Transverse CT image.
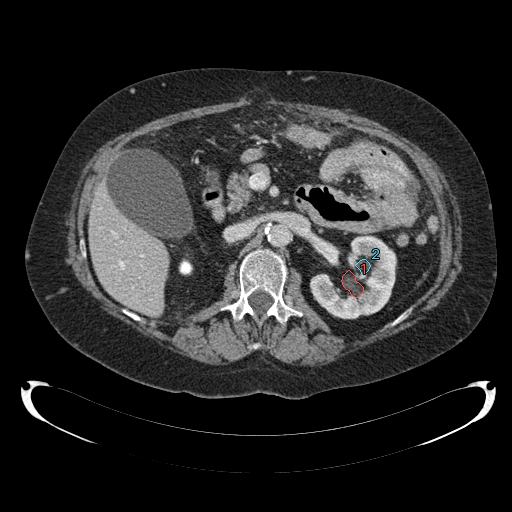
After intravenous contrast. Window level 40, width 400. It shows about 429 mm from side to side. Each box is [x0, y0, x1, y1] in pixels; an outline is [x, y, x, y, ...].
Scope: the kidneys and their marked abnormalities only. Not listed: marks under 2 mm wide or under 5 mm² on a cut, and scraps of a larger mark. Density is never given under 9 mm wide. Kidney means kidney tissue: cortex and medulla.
The right renal fossa holds no kidney. Left kidney tissue: outline [359, 236, 372, 236, 373, 238, 380, 239, 395, 253, 395, 283, 393, 289, 391, 290, 388, 302, 376, 313, 360, 316, 357, 319, 343, 319, 341, 317, 334, 316, 329, 313, 315, 300, 313, 293, 310, 289, 310, 280, 316, 274, 328, 274, 331, 278, 334, 287, 337, 289, 338, 294, 342, 298, 346, 298, 350, 296, 357, 297, 367, 289, 368, 286, 366, 285, 366, 279, 371, 275, 372, 267, 374, 266, 375, 261, 363, 255, 356, 262, 356, 264, 351, 265, 348, 263, 348, 255, 352, 250, 351, 242, 354, 239, 358, 238], at the level of its mid portion.
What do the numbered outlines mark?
1. Area marked in the left renal sinus, as with every area marked in the sinus, lesion and collecting system are not told apart; average density -5 HU, lower than the kidney tissue beside it (about 95 HU).
2. Area marked in the left renal sinus, average density 10 HU, hypodense to the adjacent parenchyma (75 HU).